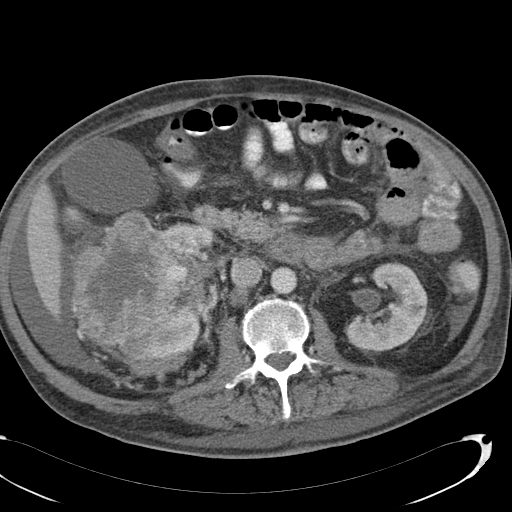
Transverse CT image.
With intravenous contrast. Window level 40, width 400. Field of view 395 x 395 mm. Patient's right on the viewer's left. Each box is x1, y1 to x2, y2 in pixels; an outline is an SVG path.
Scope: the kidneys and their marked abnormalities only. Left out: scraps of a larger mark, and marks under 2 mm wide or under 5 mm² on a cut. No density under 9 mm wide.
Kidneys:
Right kidney tissue: in two parts, outline M180 295L190 307L199 314V335L193 352L189 356L181 355L177 357L173 356L155 359L144 357L143 349L150 339L152 331L156 326L174 315L178 308V299Z and outline M180 224L192 226L198 225L205 227L210 231L212 235L211 244L205 248L203 253L198 257L197 263L194 264L190 270L184 263H181L179 261L178 249L173 243V239L171 236L165 232L166 229L172 226Z. Left kidney x1=345 y1=262 x2=430 y2=353, at the level of its interpolar region.
- Focal abnormality of the right kidney, 128 by 92 mm, outline M130 212H139L148 217L153 228L157 232L159 233L160 231H165L169 233L173 238V242L178 248L179 260L188 266L187 282L178 300L179 301L177 312L174 314L172 318L160 324L154 329L150 336V340L143 350V355L151 359L174 356L176 357L180 355H188V358L186 362L178 369L170 370L161 375L152 376L149 378L140 377L134 374L108 352L92 344L81 332L76 313L72 306L75 284L73 273V263L75 256L80 251L89 246L99 245L102 241L105 231L112 226L121 215Z; about 50 HU inside, lower than the kidney tissue beside it (about 90 HU).
- The left kidney has a focal abnormality of 8 by 4 mm, lateral part, at x1=411 y1=305 x2=424 y2=313.